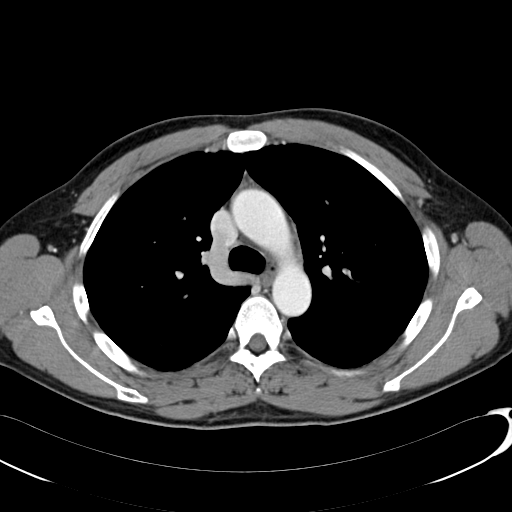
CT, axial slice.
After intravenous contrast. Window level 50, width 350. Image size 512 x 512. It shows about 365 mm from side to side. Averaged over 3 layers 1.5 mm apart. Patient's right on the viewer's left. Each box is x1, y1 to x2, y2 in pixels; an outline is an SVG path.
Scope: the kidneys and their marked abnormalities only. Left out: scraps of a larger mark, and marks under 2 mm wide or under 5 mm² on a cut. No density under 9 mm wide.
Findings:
The slice lies above the level of the kidneys, by about 19 cm; no kidney tissue is cut.